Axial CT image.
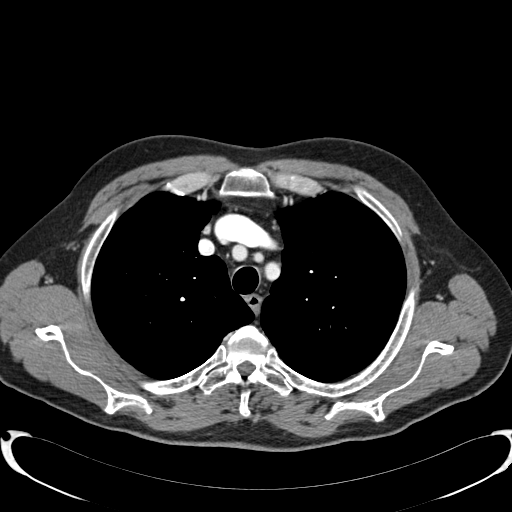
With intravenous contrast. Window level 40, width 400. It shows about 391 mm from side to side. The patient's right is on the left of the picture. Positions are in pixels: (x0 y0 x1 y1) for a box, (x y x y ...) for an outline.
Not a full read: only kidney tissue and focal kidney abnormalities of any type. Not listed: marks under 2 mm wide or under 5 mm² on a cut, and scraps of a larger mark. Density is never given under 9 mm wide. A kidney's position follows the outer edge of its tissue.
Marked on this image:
No kidney is on this slice, which lies about 25 cm above the level of the kidney.